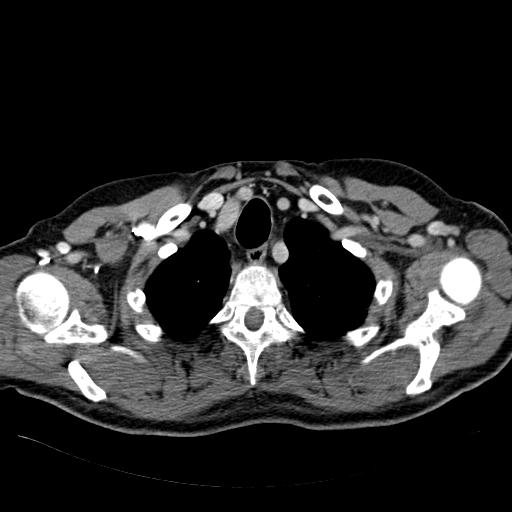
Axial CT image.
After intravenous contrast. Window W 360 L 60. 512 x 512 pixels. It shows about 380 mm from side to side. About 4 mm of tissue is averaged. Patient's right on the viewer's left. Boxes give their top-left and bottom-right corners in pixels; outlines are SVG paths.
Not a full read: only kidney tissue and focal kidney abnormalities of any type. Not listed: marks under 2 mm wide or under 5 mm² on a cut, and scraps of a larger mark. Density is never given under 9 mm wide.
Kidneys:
This slice is about 24 cm above the level of the kidneys and shows no kidney.